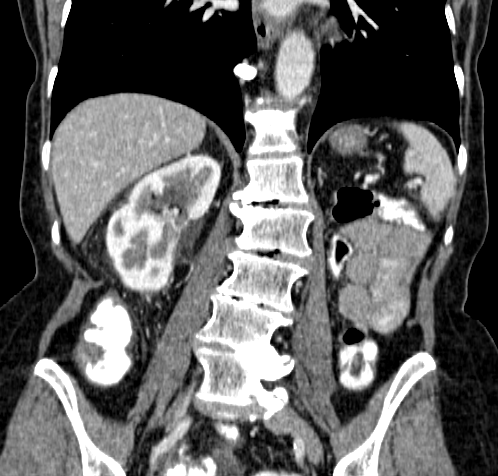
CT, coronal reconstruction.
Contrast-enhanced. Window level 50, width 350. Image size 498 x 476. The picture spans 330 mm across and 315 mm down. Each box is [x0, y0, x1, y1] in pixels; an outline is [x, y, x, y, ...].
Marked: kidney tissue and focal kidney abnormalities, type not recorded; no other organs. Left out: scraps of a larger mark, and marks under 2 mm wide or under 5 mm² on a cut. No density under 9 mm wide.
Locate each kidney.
The right renal parenchyma is at [104, 152, 223, 294]. There is no left kidney.
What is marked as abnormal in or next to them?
None to list on this cut.